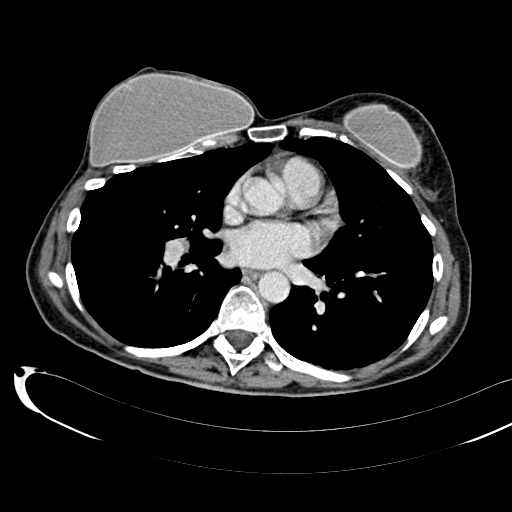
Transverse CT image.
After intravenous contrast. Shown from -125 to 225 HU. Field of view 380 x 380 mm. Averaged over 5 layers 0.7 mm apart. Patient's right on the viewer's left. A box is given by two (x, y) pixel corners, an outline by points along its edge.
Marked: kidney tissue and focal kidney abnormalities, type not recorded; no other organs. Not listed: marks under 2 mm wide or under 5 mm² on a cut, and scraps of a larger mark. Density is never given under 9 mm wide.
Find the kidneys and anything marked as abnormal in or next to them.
No kidney is on this slice, which lies about 10 cm above the level of the kidneys.